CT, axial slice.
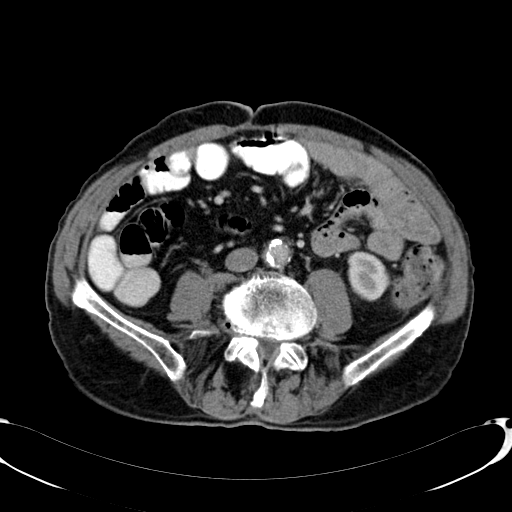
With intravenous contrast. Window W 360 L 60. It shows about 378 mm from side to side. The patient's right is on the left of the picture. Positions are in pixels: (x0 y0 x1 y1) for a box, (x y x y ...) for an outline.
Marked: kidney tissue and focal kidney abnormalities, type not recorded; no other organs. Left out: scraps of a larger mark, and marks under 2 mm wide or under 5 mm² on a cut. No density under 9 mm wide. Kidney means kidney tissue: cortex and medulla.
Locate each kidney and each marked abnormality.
No right kidney on this image. Left kidney (347 250 391 303); the slice crosses its lower pole.